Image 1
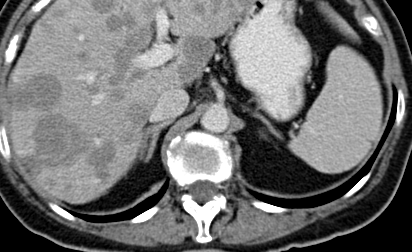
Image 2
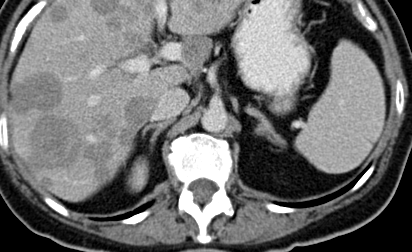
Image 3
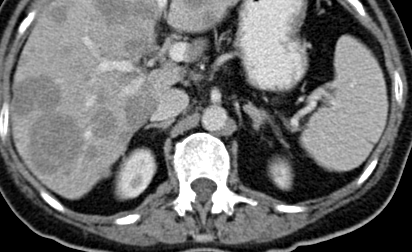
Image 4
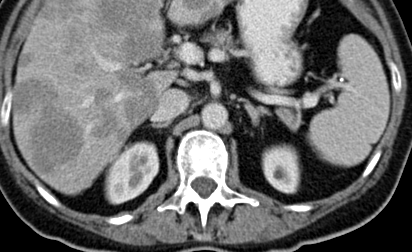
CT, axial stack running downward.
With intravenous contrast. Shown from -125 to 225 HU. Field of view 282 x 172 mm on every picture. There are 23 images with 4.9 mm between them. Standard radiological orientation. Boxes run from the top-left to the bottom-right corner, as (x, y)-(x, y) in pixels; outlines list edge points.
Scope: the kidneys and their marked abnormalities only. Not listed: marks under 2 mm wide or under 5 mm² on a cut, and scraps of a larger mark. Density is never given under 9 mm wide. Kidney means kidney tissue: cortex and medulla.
Right kidney: first seen on image 2. The left kidney comes into view on image 3. On image 4, right kidney (103, 140)-(161, 207) and left kidney (261, 144)-(302, 196). No focal abnormality is marked on images 1 to 4.
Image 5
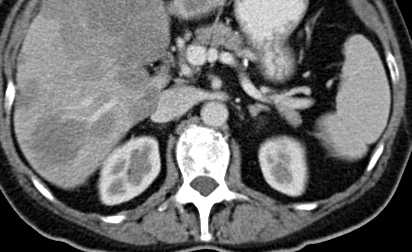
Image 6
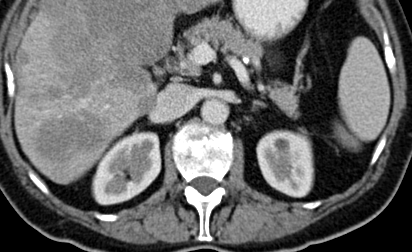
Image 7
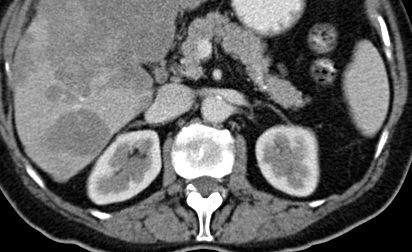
Image 6: right kidney (90, 130)-(164, 208) and left kidney (255, 129)-(316, 200). No focal abnormality is marked on images 5 to 7.
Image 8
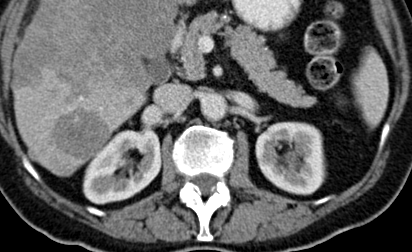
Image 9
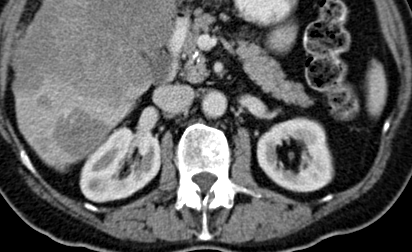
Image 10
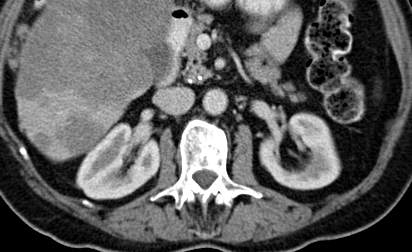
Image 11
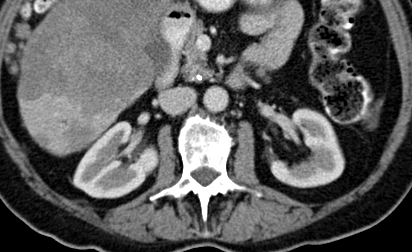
On image 11, right kidney (71, 120)-(160, 200) and left kidney (269, 107)-(347, 188). Images 8 to 11: no focal abnormality recorded.
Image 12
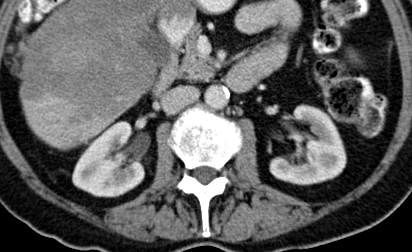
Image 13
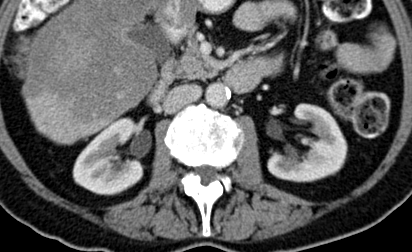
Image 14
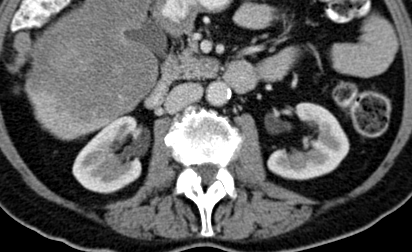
On image 13, right kidney (70, 117)-(145, 196) and left kidney (266, 102)-(349, 184). Images 12 to 14: no focal abnormality recorded.
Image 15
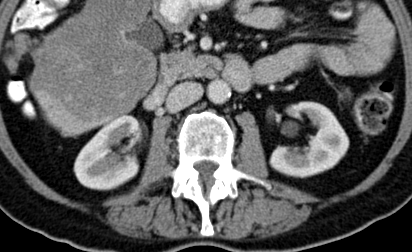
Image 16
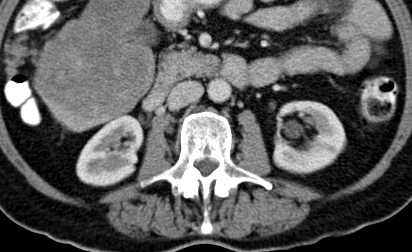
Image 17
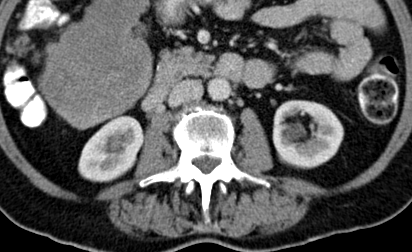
Image 15: right kidney (72, 113)-(141, 191) and left kidney (269, 100)-(351, 177). No focal abnormality is marked on images 15 to 17.
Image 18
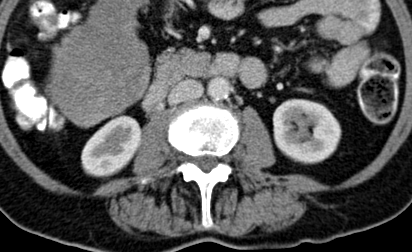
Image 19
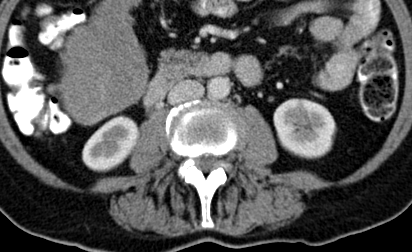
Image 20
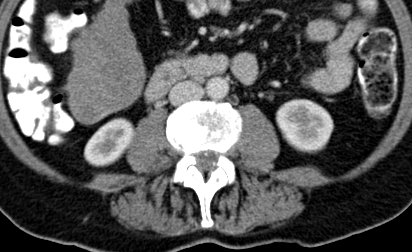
On image 19, right kidney (80, 114)-(138, 174) and left kidney (272, 97)-(338, 159). Images 18 to 20: no focal abnormality recorded.
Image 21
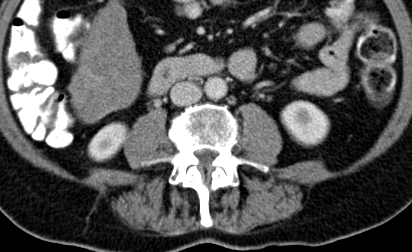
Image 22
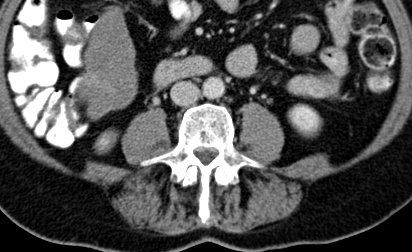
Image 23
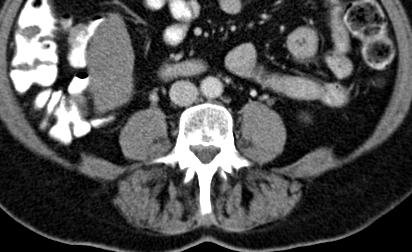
On image 21, right kidney (87, 121)-(128, 162) and left kidney (280, 99)-(330, 146). No focal abnormality is marked on images 21 to 23. The left kidney ends on image 22. The right kidney ends on image 22.
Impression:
The right kidney measures about 11 cm from pole to pole (tissue volume about 120 mL), with no marked focal abnormalities.
Left kidney: about 11 cm long, about 120 mL of kidney tissue, no marked focal abnormalities.